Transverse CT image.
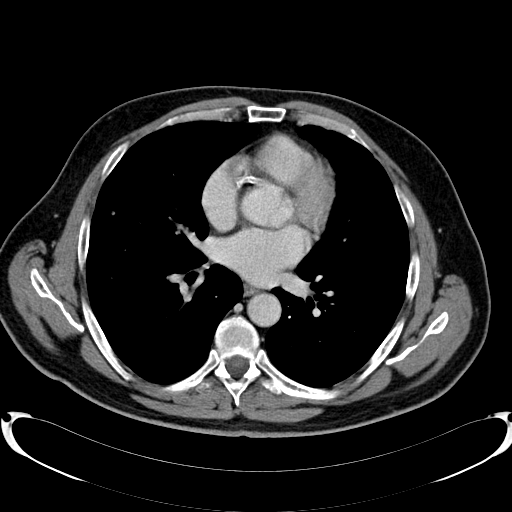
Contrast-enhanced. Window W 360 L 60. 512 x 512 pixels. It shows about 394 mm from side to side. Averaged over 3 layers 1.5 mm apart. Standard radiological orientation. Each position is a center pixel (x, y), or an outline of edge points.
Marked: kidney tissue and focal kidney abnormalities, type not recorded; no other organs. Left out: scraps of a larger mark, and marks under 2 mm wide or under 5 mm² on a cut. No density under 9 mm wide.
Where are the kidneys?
No kidney is on this slice, which lies about 12 cm above the level of the kidneys.
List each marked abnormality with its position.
None.